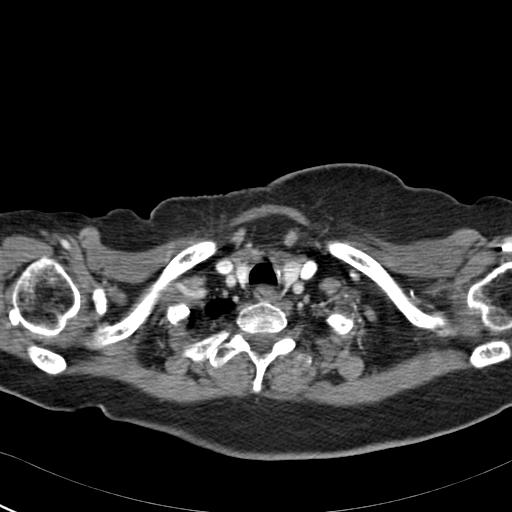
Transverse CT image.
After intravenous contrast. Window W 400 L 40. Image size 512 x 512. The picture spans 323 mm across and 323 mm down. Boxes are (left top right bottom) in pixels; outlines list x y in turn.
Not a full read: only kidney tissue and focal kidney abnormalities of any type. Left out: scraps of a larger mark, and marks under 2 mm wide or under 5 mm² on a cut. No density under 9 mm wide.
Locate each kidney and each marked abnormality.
No kidney is on this slice, which lies about 26 cm above the level of the kidneys.